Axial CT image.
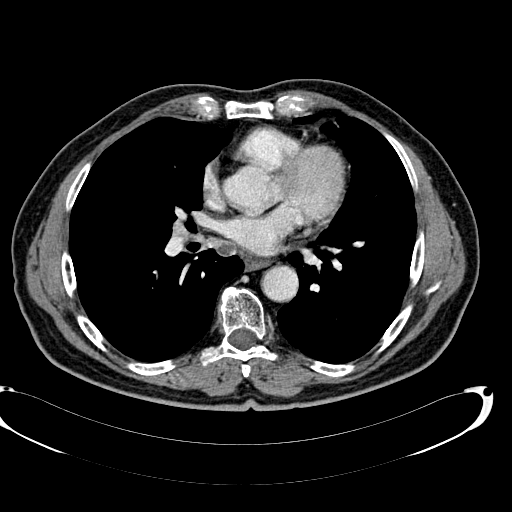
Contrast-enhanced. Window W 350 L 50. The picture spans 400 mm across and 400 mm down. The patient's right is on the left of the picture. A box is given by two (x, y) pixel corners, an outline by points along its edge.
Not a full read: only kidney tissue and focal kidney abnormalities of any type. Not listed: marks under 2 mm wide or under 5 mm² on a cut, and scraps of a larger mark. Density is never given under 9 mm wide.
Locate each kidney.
This slice is about 13 cm above the level of the kidney and shows no kidney.
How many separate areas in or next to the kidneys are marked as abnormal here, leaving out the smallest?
None.